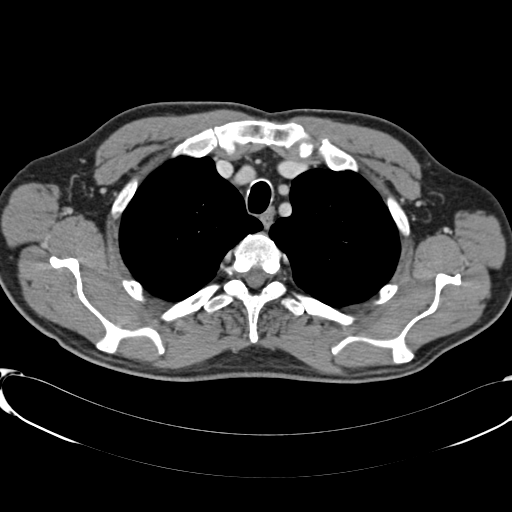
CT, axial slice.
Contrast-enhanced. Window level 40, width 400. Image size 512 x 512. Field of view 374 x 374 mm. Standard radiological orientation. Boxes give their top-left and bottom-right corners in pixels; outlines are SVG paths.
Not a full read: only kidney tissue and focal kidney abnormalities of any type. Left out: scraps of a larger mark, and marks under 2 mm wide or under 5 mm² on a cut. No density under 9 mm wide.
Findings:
The slice lies above the level of the kidneys, by about 22 cm; no kidney tissue is cut.